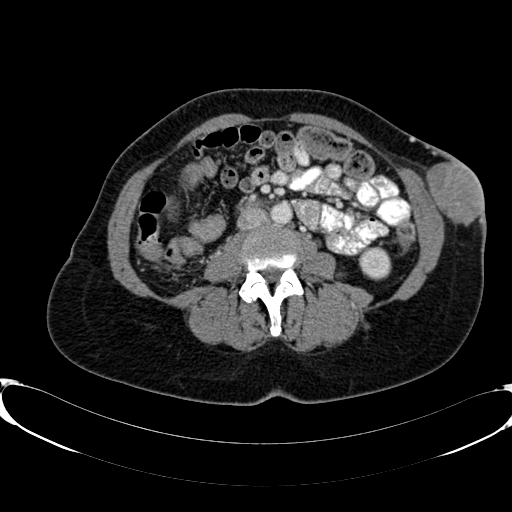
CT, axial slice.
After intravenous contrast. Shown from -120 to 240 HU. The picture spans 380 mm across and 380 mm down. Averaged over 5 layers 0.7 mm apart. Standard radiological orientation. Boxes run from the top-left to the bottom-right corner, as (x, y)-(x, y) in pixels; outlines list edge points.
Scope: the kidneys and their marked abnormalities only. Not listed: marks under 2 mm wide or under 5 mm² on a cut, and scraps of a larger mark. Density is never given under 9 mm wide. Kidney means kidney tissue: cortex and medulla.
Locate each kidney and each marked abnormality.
The right kidney ends at about this level. The left renal parenchyma is at (358, 246)-(393, 281), cut through its lower third.
No focal abnormality is marked in the left kidney on this image.